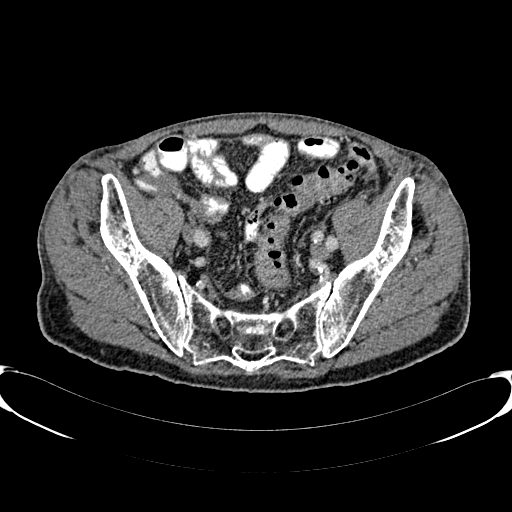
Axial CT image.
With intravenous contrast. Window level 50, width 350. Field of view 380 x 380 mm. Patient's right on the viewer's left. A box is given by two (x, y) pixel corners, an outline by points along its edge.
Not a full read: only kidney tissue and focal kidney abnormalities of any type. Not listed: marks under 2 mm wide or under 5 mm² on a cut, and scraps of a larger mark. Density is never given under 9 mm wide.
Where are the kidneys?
No kidney is on this slice, which lies roughly 13 cm below the level of the kidneys.
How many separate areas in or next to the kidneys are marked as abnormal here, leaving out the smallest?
None.